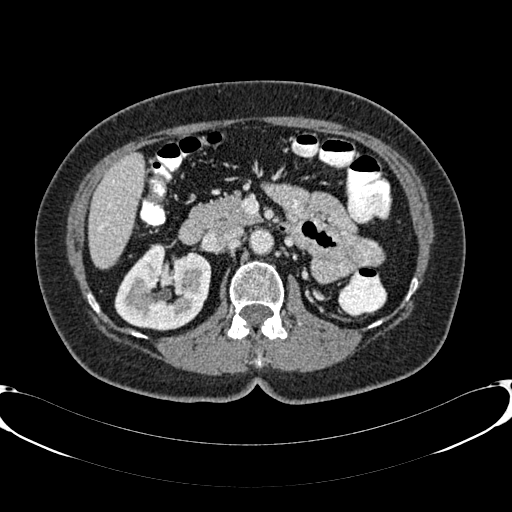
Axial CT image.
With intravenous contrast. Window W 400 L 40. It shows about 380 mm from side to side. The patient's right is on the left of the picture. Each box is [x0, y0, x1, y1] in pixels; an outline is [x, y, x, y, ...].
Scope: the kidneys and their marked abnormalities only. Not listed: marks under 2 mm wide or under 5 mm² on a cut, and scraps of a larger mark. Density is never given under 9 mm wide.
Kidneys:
Right kidney tissue: [113, 242, 213, 333]. The left renal fossa holds no kidney.
No focal abnormality is marked in the right kidney on this image.